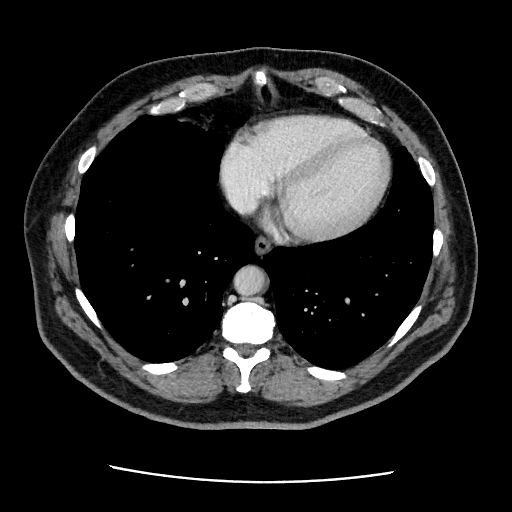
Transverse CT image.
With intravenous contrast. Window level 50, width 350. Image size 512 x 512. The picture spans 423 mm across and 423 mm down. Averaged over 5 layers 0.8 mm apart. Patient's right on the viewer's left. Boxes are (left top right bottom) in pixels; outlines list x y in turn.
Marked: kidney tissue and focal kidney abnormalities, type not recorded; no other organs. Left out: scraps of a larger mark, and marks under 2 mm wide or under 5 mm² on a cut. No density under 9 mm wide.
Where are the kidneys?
This slice is roughly 7 cm above the level of the kidneys and shows no kidney.
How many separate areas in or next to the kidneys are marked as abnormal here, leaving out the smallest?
None.